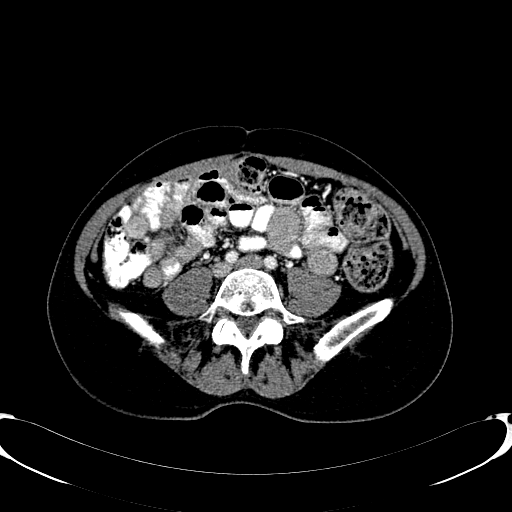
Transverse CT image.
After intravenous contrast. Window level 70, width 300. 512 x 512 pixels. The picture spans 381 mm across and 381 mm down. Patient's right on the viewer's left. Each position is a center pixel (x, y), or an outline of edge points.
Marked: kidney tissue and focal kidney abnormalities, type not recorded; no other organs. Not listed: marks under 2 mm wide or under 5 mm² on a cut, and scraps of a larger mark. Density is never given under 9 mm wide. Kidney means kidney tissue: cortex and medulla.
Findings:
The slice lies below the level of the kidneys, by about 4 cm; no kidney tissue is cut.